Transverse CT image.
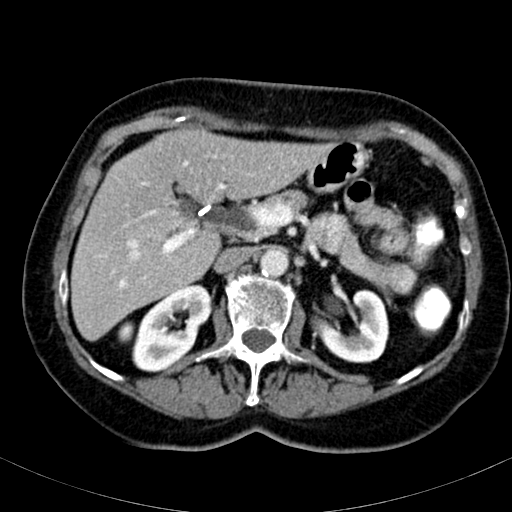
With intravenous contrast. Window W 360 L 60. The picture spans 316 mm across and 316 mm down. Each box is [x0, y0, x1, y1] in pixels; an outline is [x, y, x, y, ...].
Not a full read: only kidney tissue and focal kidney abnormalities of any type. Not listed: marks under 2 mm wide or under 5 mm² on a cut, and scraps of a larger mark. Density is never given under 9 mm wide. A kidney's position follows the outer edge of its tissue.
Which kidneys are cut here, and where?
Right kidney tissue: [132, 284, 213, 373]. Left kidney [312, 288, 391, 364], at the level of its mid portion.
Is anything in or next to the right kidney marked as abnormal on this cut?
No. No abnormality is recorded in the right kidney on this cut.
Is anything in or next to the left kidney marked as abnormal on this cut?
No. The left kidney shows no marked abnormality here.